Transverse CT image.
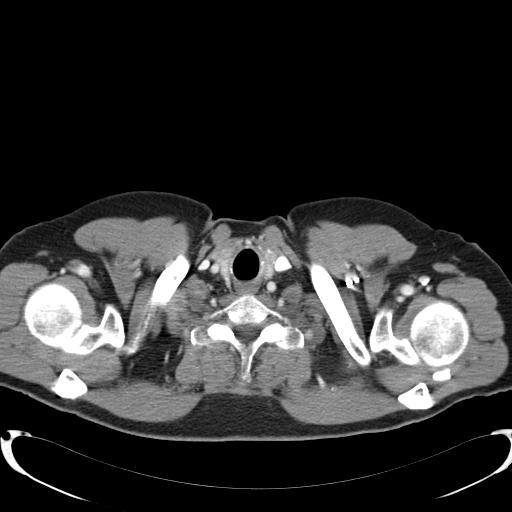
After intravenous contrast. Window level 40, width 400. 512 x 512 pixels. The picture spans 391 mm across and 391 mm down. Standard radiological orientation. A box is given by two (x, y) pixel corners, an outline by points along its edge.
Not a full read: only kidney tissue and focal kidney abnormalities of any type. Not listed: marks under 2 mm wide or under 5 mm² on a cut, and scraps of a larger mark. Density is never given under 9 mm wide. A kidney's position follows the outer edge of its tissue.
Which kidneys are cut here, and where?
No kidney is on this slice, which lies roughly 32 cm above the level of the kidney.
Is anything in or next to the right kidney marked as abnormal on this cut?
No.
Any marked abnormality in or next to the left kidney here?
No.